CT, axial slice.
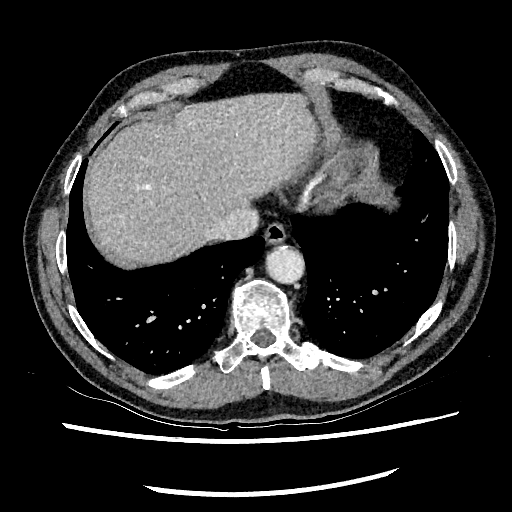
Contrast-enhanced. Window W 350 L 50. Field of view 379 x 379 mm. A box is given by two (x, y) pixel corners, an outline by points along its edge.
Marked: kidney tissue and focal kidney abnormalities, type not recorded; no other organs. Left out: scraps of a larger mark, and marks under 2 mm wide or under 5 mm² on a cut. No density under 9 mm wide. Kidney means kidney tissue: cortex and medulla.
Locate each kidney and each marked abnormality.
No kidney is on this slice, which lies about 7 cm above the level of the kidneys.